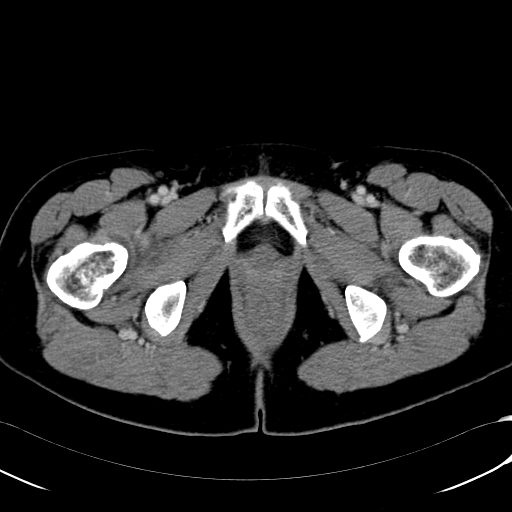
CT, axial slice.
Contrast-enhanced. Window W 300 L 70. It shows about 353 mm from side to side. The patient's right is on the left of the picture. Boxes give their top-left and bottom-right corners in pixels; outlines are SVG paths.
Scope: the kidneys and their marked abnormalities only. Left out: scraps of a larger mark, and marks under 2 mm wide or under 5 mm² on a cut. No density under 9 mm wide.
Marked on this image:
No kidney is on this slice, which lies roughly 20 cm below the level of the kidneys.